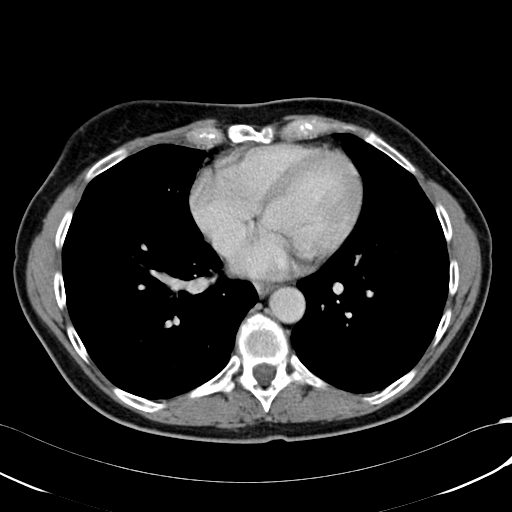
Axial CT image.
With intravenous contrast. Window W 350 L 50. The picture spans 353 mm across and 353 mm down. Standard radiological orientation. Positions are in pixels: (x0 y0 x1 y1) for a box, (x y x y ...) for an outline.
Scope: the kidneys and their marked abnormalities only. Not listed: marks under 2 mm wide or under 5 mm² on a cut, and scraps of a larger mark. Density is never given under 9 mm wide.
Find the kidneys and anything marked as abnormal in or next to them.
No kidney is on this slice, which lies roughly 9 cm above the level of the kidneys.